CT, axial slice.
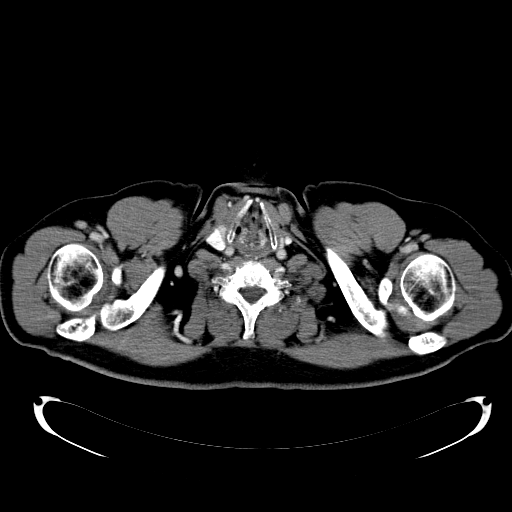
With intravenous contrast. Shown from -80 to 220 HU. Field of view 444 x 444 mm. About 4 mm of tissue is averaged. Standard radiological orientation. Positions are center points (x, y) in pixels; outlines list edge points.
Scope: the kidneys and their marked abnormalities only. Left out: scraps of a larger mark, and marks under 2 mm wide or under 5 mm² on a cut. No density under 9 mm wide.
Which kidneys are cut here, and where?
This slice is about 31 cm above the level of the kidneys and shows no kidney.
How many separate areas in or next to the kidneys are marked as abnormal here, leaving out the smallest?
None.